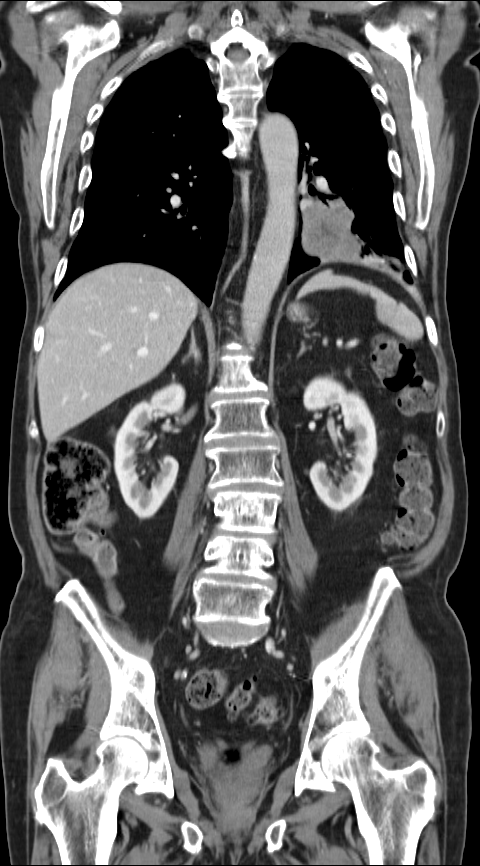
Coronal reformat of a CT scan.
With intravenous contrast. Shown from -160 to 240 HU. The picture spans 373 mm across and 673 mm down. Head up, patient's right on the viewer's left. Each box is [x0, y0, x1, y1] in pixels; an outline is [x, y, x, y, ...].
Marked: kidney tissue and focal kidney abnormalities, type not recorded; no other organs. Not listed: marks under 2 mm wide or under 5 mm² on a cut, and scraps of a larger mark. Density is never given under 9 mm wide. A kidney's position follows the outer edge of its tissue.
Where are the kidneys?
Right kidney tissue: outline [171, 384, 178, 384, 184, 388, 186, 397, 182, 408, 182, 412, 171, 415, 163, 409, 155, 409, 153, 411, 152, 420, 149, 426, 144, 430, 146, 436, 144, 436, 139, 441, 137, 446, 136, 469, 142, 484, 146, 488, 150, 489, 161, 469, 160, 466, 163, 463, 164, 459, 167, 456, 172, 456, 177, 460, 178, 463, 176, 481, 174, 487, 168, 494, 157, 512, 149, 519, 140, 519, 125, 503, 121, 493, 115, 472, 115, 441, 118, 431, 122, 426, 127, 415, 140, 402, 143, 400, 148, 401, 156, 393]. Left kidney tissue: outline [318, 377, 329, 378, 339, 383, 348, 392, 354, 392, 363, 398, 367, 403, 367, 406, 374, 419, 376, 427, 378, 453, 373, 466, 372, 477, 365, 488, 362, 496, 352, 503, 344, 511, 334, 511, 329, 509, 325, 505, 319, 498, 312, 484, 309, 473, 312, 466, 318, 460, 321, 460, 324, 462, 328, 469, 328, 475, 334, 484, 336, 486, 341, 486, 354, 464, 355, 432, 353, 430, 349, 431, 345, 428, 341, 405, 339, 403, 331, 403, 325, 409, 315, 411, 311, 411, 305, 407, 305, 388, 311, 381].
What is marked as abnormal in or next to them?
No focal abnormality is marked in either kidney on this image.